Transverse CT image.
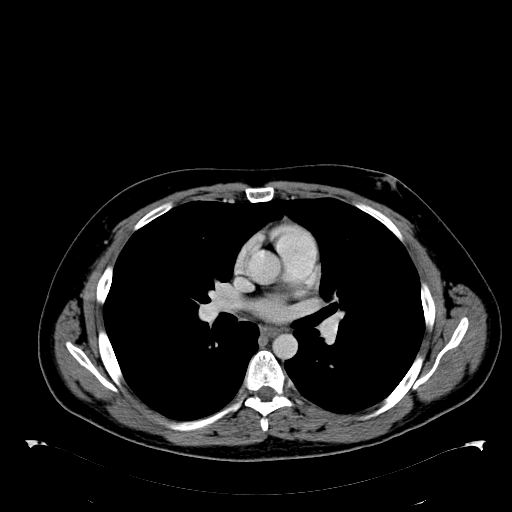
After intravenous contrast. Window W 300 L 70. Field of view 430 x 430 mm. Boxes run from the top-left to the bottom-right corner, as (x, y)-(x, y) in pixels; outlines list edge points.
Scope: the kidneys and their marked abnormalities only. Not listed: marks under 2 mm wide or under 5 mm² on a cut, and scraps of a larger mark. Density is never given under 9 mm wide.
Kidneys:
This slice is about 15 cm above the level of the kidneys and shows no kidney.